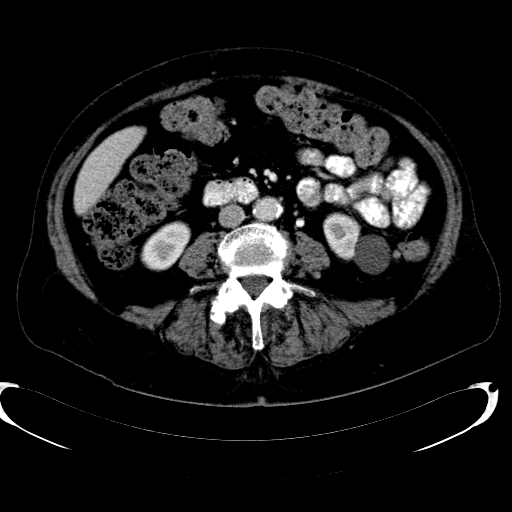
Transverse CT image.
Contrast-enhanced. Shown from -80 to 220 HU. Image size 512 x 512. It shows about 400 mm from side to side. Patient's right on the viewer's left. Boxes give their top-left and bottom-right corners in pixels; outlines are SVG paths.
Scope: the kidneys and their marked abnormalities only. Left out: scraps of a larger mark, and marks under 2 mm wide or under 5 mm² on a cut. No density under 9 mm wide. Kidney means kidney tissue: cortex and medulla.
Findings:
Right kidney x1=140 y1=219 x2=191 y2=272, at the level of its lower third. Left kidney tissue: outline M333 214H340L351 218L358 224L360 231L363 234H366L365 237L359 238L355 244L354 259H343L331 248L328 243L324 233V223L326 219Z, at the level of its lower third.
| Finding | Site and notes | Size | Density | Location |
|---|---|---|---|---|
| focal abnormality, left kidney | posterolateral part | 32 x 28 mm | mean about 10 HU, close to water in density, lower than the kidney tissue beside it (about 130 HU) | outline M367 235H376L378 237L383 238L390 249V264L379 274H371L365 272L354 259L355 243L358 238Z |
The right kidney shows no marked focal abnormality here.